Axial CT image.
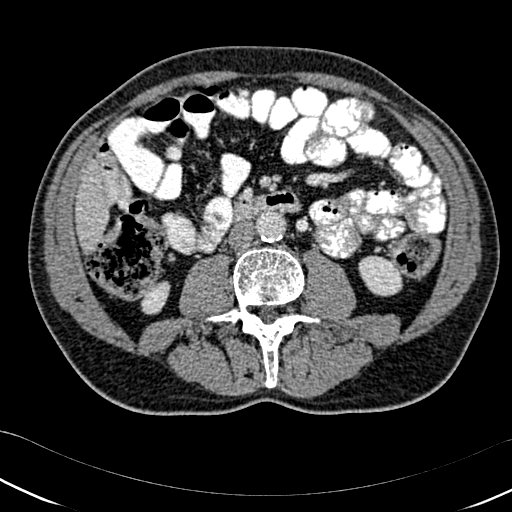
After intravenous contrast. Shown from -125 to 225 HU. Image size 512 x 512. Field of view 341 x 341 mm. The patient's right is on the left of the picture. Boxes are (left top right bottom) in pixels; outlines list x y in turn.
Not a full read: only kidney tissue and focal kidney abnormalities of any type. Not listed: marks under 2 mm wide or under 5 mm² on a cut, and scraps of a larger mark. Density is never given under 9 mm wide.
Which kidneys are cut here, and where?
The right renal parenchyma is at (139 277 173 317); the slice crosses its lower pole. Left kidney tissue: (355 253 406 299); the slice crosses its lower pole.
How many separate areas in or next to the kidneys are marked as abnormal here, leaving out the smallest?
None.
No focal abnormality is recorded in either kidney on this cut.